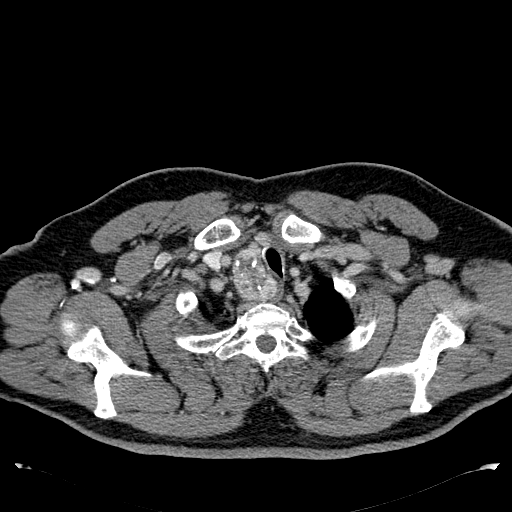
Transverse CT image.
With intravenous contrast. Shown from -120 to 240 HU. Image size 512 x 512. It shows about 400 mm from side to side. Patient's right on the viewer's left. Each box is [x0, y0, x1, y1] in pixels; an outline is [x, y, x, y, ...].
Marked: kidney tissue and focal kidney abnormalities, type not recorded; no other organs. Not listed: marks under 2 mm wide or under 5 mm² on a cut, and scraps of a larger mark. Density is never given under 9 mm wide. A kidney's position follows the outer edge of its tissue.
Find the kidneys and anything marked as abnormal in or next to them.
The slice lies above the level of the kidneys, by about 26 cm; no kidney tissue is cut.